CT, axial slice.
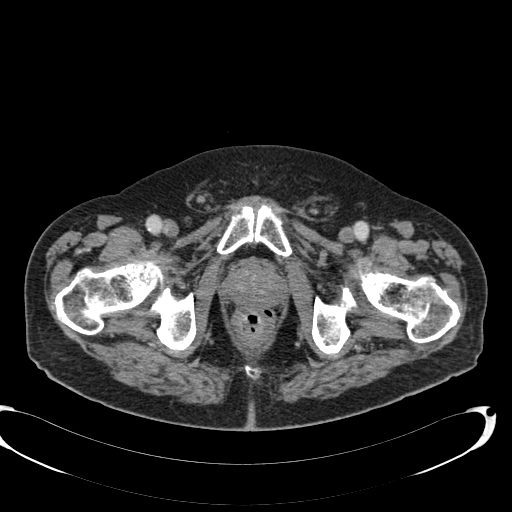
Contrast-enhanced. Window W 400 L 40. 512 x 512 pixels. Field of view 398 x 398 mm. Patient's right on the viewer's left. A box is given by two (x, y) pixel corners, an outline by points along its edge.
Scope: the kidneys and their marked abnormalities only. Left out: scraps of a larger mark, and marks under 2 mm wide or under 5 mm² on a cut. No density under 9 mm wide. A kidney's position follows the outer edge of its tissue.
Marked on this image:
The slice lies below the level of the kidneys, by about 21 cm; no kidney tissue is cut.